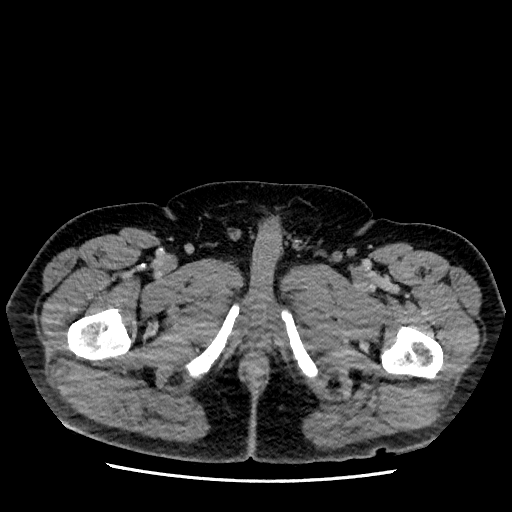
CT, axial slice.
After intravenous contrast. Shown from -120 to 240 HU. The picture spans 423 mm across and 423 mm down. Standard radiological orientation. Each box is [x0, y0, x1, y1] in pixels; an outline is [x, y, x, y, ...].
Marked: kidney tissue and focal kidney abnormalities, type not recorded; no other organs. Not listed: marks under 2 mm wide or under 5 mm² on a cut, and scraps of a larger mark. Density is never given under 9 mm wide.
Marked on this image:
This slice is about 20 cm below the level of the kidneys and shows no kidney.